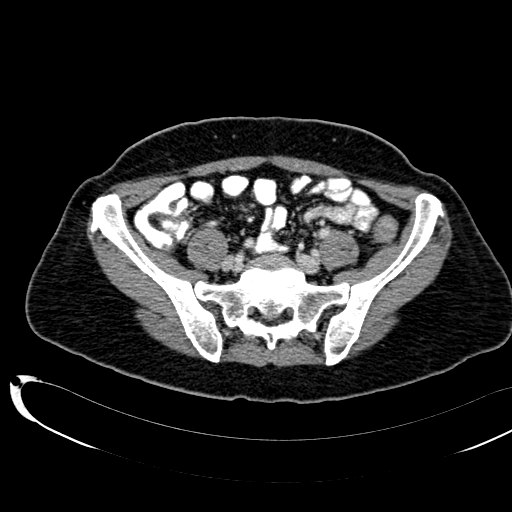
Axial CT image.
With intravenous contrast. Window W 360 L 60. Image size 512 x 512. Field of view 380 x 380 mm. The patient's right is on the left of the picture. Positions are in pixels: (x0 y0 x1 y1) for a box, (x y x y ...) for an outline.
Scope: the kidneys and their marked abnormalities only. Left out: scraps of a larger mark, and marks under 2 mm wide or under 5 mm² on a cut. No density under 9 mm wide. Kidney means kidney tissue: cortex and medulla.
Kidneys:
No kidney is on this slice, which lies about 6 cm below the level of the kidneys.